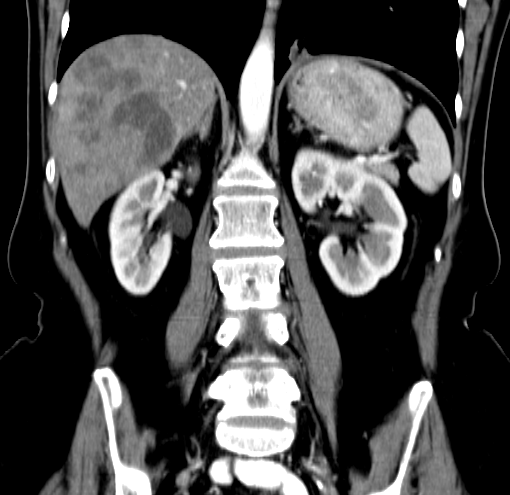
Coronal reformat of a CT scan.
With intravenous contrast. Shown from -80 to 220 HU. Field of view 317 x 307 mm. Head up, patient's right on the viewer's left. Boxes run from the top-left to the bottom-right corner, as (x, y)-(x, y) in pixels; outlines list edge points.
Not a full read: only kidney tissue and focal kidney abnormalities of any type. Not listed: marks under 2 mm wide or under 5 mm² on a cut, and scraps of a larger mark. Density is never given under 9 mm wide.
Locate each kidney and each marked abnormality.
Right kidney tissue: outline (152, 173) (164, 174) (165, 181) (159, 202) (144, 214) (141, 227) (141, 244) (145, 248) (146, 252) (148, 253) (155, 242) (165, 232) (168, 232) (171, 234) (172, 246) (167, 265) (152, 290) (145, 295) (135, 295) (128, 292) (123, 287) (115, 273) (111, 257) (109, 222) (112, 210) (120, 195) (127, 189) (132, 182). Left kidney tissue: outline (304, 149) (317, 150) (320, 152) (328, 153) (340, 159) (350, 161) (365, 171) (379, 177) (392, 189) (403, 206) (404, 213) (407, 219) (407, 225) (403, 237) (403, 247) (399, 261) (391, 273) (383, 276) (372, 290) (363, 295) (348, 295) (338, 289) (323, 265) (319, 254) (319, 248) (323, 240) (327, 236) (335, 235) (339, 237) (339, 245) (341, 248) (341, 252) (344, 255) (356, 256) (361, 249) (366, 245) (366, 225) (371, 222) (372, 220) (362, 206) (359, 206) (357, 210) (351, 208) (345, 208) (343, 202) (339, 200) (335, 191) (332, 187) (319, 200) (314, 211) (307, 212) (302, 209) (295, 196) (292, 181) (292, 172) (298, 153).
No focal abnormality is marked in either kidney on this image.